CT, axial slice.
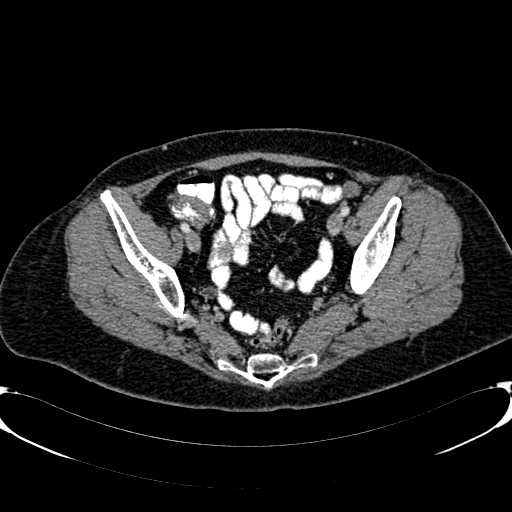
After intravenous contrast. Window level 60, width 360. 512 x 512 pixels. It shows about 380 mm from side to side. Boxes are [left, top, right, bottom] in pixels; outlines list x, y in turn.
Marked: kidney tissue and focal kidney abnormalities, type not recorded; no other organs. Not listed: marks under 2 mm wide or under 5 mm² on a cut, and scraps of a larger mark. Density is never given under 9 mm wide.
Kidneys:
No kidney is on this slice, which lies about 10 cm below the level of the kidney.